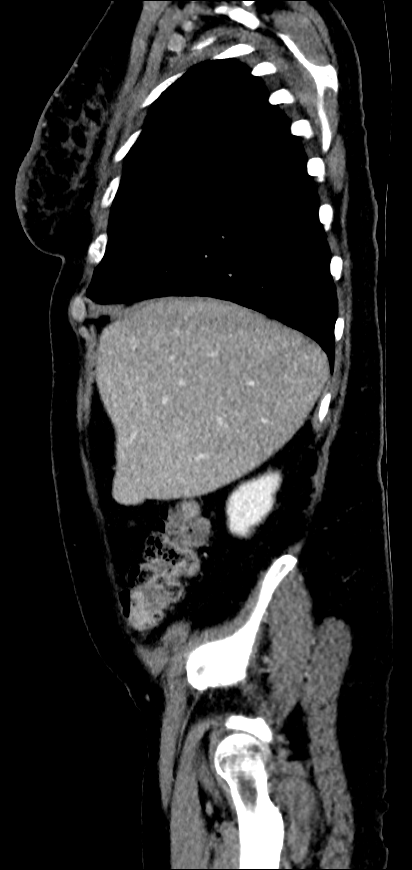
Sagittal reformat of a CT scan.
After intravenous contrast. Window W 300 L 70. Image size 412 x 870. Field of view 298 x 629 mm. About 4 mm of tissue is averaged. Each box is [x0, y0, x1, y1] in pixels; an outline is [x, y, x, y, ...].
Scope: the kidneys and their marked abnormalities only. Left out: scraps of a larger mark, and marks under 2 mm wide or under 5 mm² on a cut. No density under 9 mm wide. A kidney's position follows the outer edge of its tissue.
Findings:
Right kidney tissue: outline [268, 473, 276, 473, 279, 475, 279, 485, 275, 490, 273, 496, 273, 508, 266, 516, 259, 520, 252, 527, 250, 534, 245, 536, 233, 534, 228, 527, 227, 520, 227, 505, 232, 495, 236, 489, 246, 481, 258, 478].
The right kidney shows no marked abnormality here.